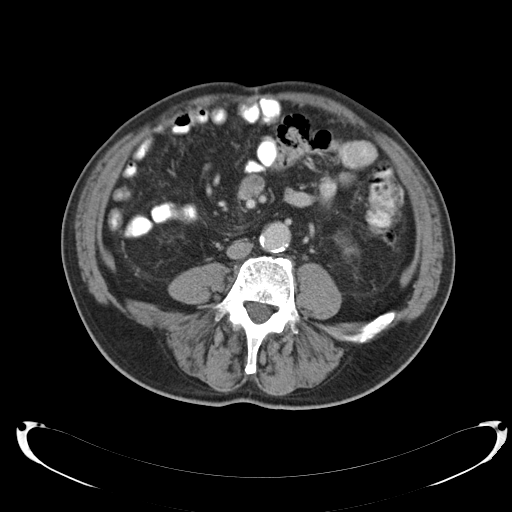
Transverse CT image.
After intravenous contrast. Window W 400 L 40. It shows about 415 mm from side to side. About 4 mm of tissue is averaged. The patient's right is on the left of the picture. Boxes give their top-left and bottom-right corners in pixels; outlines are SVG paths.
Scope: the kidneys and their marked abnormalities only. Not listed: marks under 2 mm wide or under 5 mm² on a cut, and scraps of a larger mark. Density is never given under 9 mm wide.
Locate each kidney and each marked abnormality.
The right kidney ends at about this level. Left kidney tissue: outline M337 234H342L344 237L348 239L349 242L353 246L357 247L359 250V254L354 255L353 257L349 258L347 255H345L343 252V249L339 246L336 242V240L334 239Z, cut through its lower pole.
No lesion is recorded in the left kidney on this cut.